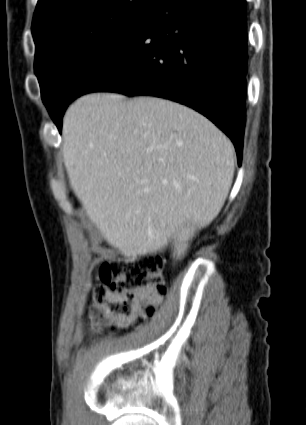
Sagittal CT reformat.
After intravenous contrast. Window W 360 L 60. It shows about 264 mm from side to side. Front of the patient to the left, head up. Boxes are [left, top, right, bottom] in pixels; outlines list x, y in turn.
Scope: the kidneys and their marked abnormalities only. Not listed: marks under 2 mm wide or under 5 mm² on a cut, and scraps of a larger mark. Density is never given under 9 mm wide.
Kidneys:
Right kidney tissue: [172, 230, 191, 260].
Lesion of the right kidney, at [194, 231, 200, 237]; smaller than 5 mm in this plane.